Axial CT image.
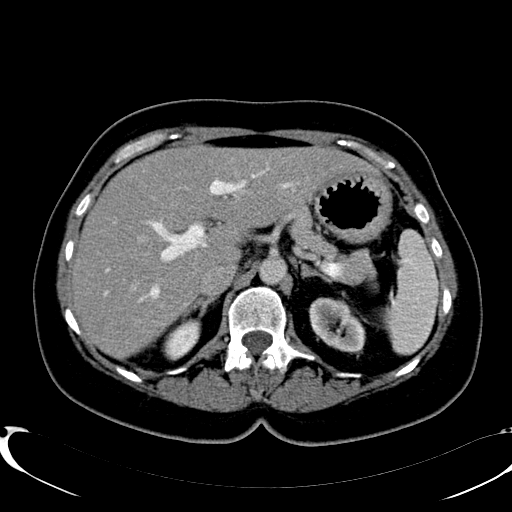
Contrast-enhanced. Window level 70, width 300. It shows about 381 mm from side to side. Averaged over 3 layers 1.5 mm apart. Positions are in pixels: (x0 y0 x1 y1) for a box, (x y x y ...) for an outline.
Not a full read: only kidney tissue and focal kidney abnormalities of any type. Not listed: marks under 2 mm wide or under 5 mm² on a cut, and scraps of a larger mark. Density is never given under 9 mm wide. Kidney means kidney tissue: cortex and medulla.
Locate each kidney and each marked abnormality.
Right kidney tissue: (162 319 201 362), at the level of its upper pole. Left kidney (307 296 366 355), cut through its upper pole.
No focal abnormality is marked in either kidney on this image.